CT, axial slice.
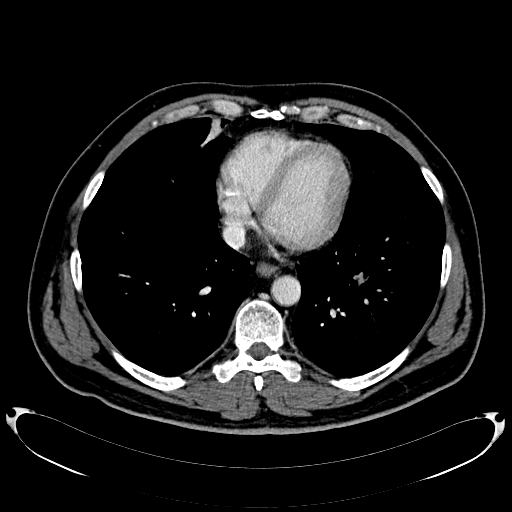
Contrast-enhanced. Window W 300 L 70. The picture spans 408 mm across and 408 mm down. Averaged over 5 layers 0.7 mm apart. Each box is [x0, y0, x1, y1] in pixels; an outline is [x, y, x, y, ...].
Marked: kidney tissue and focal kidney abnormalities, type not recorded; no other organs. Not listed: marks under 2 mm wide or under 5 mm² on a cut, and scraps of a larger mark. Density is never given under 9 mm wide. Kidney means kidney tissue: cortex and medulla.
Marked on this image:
No kidney is on this slice, which lies roughly 12 cm above the level of the kidneys.